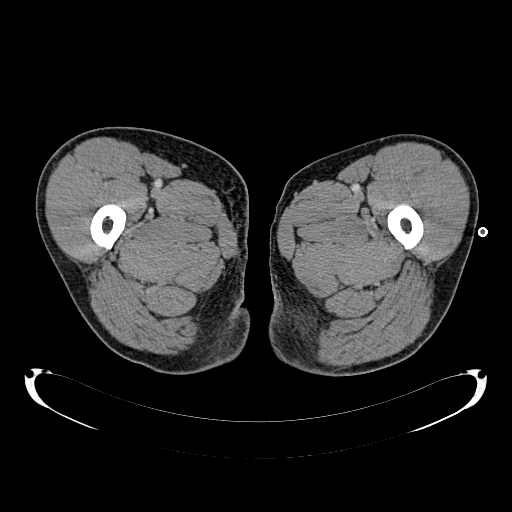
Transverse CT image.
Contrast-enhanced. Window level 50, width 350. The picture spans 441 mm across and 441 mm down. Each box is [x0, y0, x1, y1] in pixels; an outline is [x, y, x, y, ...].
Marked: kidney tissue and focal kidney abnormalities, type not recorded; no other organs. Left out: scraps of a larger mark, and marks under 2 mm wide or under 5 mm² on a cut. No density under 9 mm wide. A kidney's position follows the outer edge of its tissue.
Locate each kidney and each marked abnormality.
The slice lies below the level of the kidneys, by about 26 cm; no kidney tissue is cut.